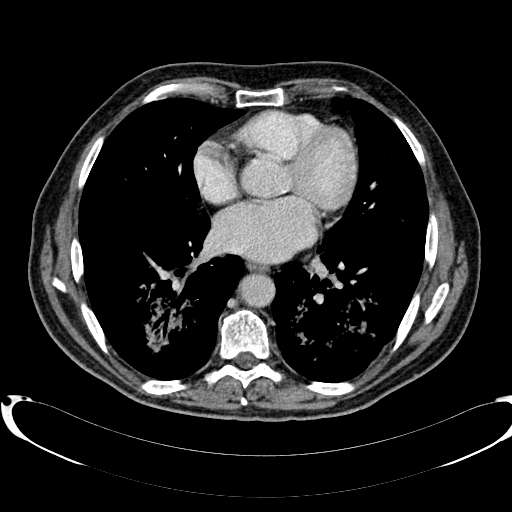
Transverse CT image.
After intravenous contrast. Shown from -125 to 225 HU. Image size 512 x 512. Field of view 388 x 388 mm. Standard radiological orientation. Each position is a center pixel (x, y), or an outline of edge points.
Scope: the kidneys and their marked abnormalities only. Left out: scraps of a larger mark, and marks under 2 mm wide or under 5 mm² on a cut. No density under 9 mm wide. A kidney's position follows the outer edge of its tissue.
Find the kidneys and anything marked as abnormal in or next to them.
The slice lies above the level of the kidneys, by about 14 cm; no kidney tissue is cut.